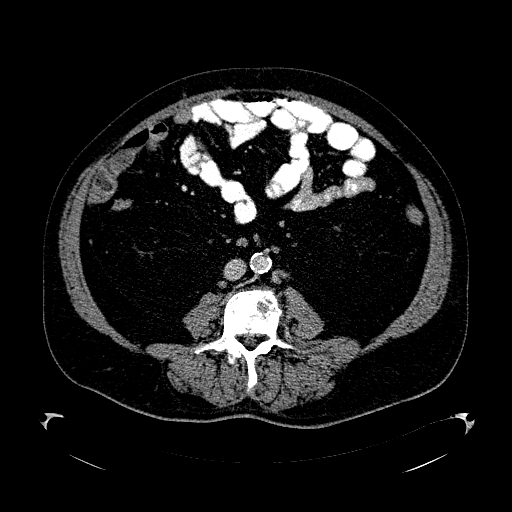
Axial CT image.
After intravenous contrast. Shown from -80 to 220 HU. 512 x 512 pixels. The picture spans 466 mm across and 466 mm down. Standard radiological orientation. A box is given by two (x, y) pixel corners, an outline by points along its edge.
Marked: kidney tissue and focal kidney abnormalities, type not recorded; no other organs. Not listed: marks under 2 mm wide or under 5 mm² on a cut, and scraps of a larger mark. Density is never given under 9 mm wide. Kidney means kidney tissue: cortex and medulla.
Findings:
No kidney is on this slice, which lies less than 3 cm below the level of the kidneys.